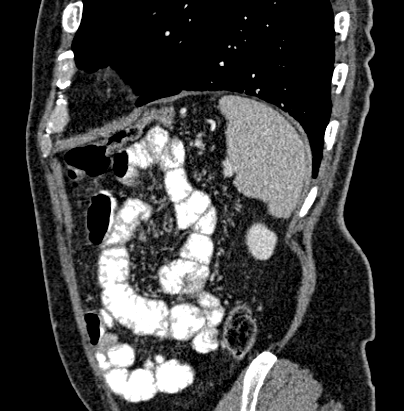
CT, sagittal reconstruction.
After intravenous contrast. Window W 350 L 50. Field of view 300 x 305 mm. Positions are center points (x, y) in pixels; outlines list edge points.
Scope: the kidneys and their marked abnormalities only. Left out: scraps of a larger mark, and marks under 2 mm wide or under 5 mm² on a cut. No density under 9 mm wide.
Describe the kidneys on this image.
Left kidney tissue: outline (255, 223) (261, 224) (272, 234) (274, 234) (275, 237) (276, 242) (275, 249) (270, 257) (266, 260) (259, 260) (250, 256) (246, 249) (247, 234).
The left kidney shows no marked lesion here.